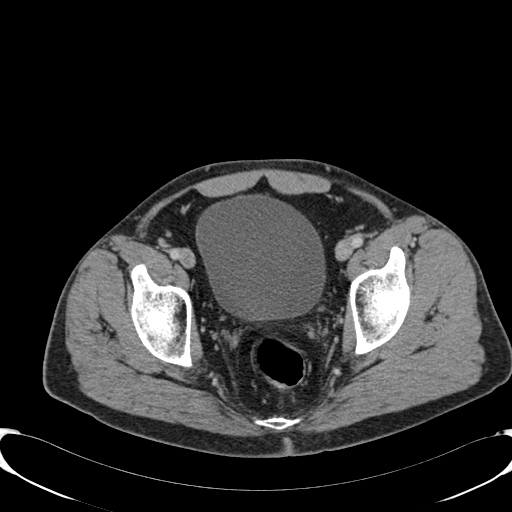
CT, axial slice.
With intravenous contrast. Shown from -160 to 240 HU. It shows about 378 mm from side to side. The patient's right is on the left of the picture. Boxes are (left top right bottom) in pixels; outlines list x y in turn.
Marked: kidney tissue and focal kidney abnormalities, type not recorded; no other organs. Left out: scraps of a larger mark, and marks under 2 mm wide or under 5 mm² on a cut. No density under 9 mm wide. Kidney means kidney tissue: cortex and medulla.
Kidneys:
This slice is about 12 cm below the level of the kidney and shows no kidney.